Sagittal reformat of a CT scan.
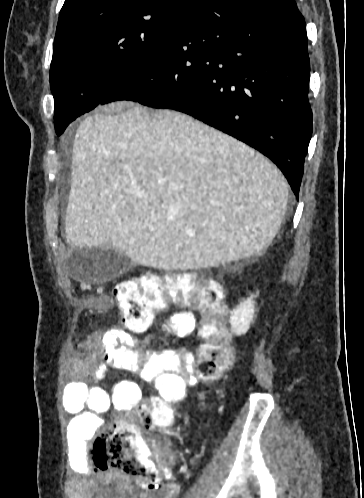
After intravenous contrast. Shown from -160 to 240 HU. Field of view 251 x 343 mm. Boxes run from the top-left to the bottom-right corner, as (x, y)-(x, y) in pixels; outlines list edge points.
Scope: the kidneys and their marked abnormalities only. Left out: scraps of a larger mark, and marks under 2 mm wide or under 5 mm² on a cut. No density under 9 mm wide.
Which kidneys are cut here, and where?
Right kidney tissue: outline (242, 302) (254, 302) (253, 310) (250, 316) (250, 324) (246, 333) (235, 333) (235, 331) (230, 321) (233, 319) (235, 311) (238, 308) (238, 305).
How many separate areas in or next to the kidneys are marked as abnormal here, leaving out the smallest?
None.
No focal abnormality is marked in the right kidney on this image.